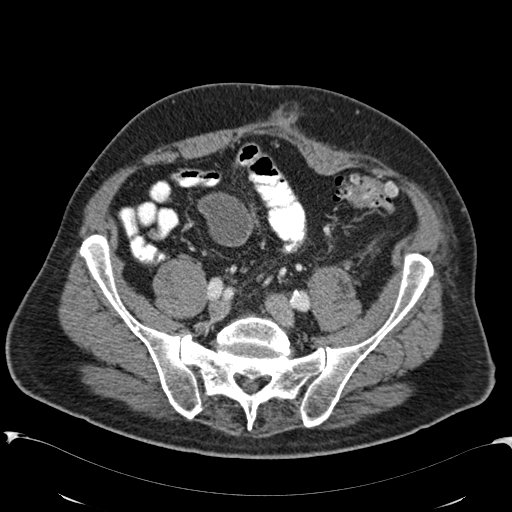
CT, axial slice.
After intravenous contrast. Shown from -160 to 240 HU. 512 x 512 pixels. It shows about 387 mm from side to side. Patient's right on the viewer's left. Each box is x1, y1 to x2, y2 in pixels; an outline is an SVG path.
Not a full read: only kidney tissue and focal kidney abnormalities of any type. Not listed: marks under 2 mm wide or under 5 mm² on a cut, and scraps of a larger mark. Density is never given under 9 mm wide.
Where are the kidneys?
This slice is about 8 cm below the level of the kidneys and shows no kidney.
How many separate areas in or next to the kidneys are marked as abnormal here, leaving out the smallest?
None.